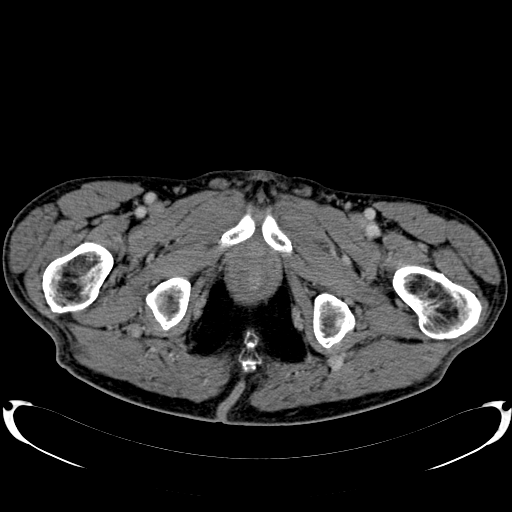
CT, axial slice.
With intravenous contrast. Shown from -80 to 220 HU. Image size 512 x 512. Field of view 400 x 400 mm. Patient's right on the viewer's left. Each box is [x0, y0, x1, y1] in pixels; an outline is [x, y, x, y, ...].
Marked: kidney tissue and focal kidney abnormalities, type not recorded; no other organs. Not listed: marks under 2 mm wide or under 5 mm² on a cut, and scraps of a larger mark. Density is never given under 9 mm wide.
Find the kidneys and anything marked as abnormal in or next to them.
No kidney is on this slice, which lies about 19 cm below the level of the kidneys.